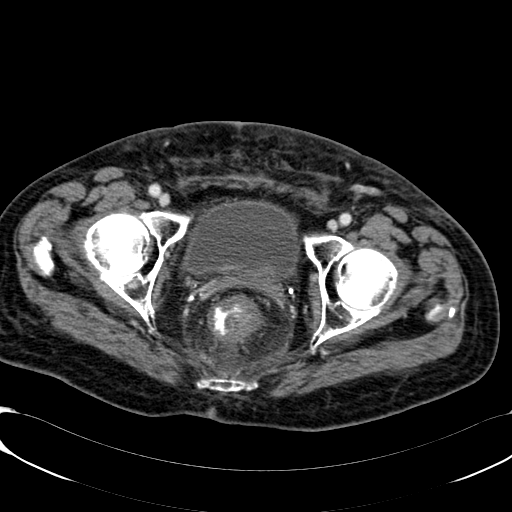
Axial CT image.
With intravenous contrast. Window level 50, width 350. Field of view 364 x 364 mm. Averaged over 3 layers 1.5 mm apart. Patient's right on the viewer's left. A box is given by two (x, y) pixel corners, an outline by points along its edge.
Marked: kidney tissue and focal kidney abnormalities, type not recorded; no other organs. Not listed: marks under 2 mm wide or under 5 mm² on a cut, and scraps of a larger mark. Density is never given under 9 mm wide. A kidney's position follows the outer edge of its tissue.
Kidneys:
The slice lies below the level of the kidneys, by roughly 15 cm; no kidney tissue is cut.